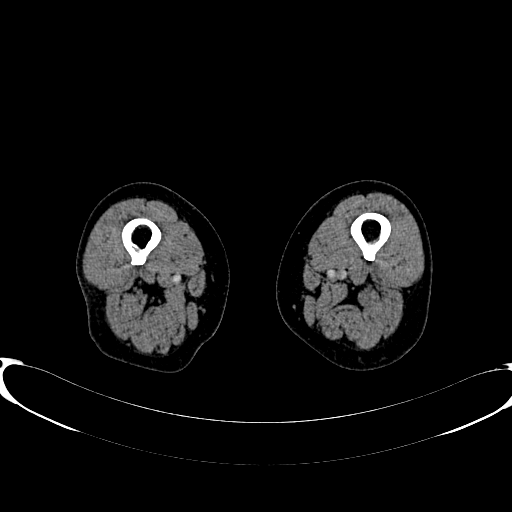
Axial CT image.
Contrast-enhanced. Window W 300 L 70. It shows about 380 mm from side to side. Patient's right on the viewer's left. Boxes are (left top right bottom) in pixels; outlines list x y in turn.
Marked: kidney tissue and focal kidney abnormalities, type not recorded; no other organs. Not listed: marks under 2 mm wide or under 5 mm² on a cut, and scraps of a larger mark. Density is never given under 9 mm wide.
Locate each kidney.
The slice lies below the level of the kidneys, by roughly 41 cm; no kidney tissue is cut.
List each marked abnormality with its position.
None.